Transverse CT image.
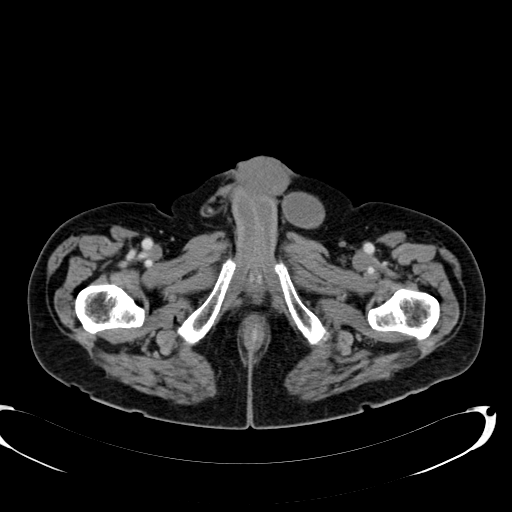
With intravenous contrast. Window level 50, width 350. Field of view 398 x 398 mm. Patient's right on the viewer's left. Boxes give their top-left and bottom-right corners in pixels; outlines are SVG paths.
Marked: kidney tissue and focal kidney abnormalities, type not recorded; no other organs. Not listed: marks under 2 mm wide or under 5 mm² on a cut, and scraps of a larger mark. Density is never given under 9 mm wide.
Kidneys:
No kidney is on this slice, which lies about 25 cm below the level of the kidneys.